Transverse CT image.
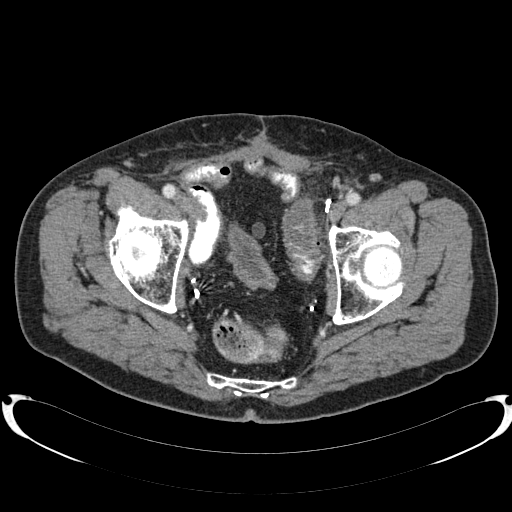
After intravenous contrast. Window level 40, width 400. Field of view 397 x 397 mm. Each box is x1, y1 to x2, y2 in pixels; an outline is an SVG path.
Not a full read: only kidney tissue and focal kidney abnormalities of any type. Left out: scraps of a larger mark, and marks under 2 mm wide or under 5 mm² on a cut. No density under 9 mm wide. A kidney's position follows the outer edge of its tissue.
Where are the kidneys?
The slice lies below the level of the kidneys, by about 14 cm; no kidney tissue is cut.
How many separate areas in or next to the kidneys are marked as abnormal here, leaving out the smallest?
None.